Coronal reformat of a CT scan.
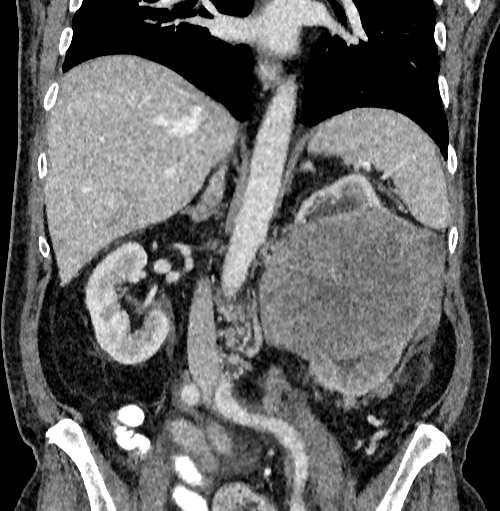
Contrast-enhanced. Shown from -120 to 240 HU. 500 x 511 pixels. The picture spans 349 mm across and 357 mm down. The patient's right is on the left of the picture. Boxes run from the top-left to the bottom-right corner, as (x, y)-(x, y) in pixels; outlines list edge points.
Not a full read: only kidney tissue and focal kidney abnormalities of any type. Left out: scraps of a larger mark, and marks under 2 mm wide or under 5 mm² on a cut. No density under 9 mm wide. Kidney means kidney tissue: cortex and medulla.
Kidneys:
Right kidney tissue: (84, 241)-(171, 368). Left kidney tissue: outline (350, 174) (359, 174) (365, 176) (371, 182) (377, 195) (384, 205) (366, 205) (363, 207) (363, 209) (354, 210) (353, 213) (345, 215) (332, 215) (330, 217) (314, 219) (310, 223) (305, 225) (296, 224) (297, 211) (309, 196) (315, 191) (329, 186) (342, 177).
144 by 126 mm focal lesion of the left kidney, outline (363, 205) (380, 205) (386, 207) (390, 212) (394, 214) (395, 218) (393, 219) (395, 220) (406, 220) (416, 224) (420, 228) (426, 228) (438, 234) (438, 236) (445, 244) (446, 259) (444, 267) (444, 281) (442, 285) (441, 305) (436, 327) (432, 334) (420, 339) (417, 343) (410, 343) (405, 348) (403, 358) (393, 367) (387, 379) (387, 380) (391, 382) (390, 384) (393, 387) (393, 390) (387, 396) (381, 397) (377, 393) (365, 394) (355, 399) (354, 406) (345, 409) (340, 406) (343, 400) (341, 399) (339, 394) (333, 391) (321, 392) (318, 389) (311, 373) (309, 361) (297, 356) (280, 346) (276, 346) (268, 338) (268, 333) (265, 324) (265, 310) (262, 308) (264, 302) (262, 299) (264, 295) (262, 292) (262, 281) (263, 276) (267, 272) (269, 266) (274, 259) (275, 255) (272, 253) (272, 246) (276, 243) (276, 241) (284, 241) (288, 237) (291, 232) (288, 229) (288, 226) (303, 225) (313, 219) (328, 217) (332, 214) (352, 213) (354, 209) (362, 208); about 55 HU inside, above the adjacent parenchyma (30 HU).
No focal lesion is recorded in the right kidney on this cut.